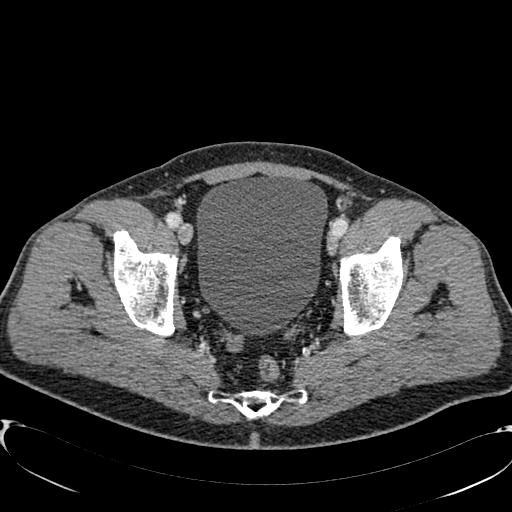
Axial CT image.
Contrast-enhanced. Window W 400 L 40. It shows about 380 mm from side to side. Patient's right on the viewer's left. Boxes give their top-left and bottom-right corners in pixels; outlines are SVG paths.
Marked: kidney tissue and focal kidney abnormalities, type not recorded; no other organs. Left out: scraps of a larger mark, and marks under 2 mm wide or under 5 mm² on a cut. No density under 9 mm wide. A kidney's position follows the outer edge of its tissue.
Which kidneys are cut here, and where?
This slice is roughly 15 cm below the level of the kidney and shows no kidney.
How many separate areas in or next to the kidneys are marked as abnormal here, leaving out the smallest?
None.